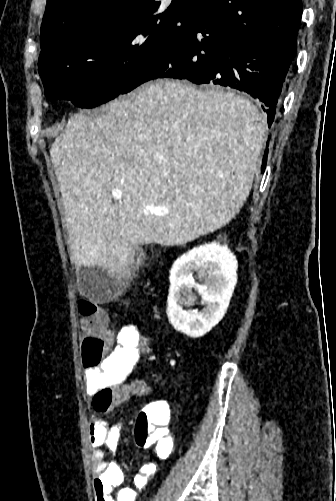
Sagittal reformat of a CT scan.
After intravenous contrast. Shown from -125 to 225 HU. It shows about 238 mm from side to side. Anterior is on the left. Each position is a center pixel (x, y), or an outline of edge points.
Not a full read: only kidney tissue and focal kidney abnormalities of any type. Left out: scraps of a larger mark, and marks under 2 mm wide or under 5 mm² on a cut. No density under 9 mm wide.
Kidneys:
Right kidney tissue: outline (209, 242) (217, 242) (221, 246) (228, 245) (228, 250) (235, 258) (237, 279) (234, 281) (233, 293) (229, 299) (226, 309) (223, 312) (221, 319) (212, 329) (207, 331) (202, 336) (192, 337) (175, 327) (170, 320) (167, 308) (170, 306) (168, 305) (168, 297) (169, 291) (172, 288) (172, 285) (169, 278) (173, 272) (176, 263) (183, 256) (191, 252) (193, 248) (200, 247) (203, 244).
Lesion of the right kidney, 10 mm, at center (222, 239).